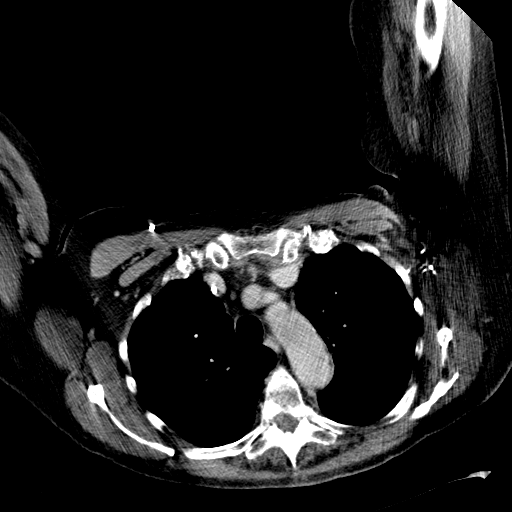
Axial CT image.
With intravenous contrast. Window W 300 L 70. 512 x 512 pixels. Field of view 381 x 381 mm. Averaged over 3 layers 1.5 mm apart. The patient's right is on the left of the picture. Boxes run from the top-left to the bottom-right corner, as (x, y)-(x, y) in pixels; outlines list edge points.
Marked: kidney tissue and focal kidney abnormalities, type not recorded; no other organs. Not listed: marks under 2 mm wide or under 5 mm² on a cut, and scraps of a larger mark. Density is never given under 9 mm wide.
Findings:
The slice lies above the level of the kidneys, by about 16 cm; no kidney tissue is cut.